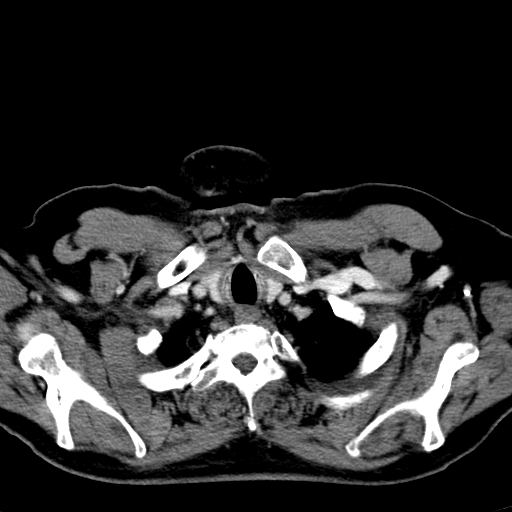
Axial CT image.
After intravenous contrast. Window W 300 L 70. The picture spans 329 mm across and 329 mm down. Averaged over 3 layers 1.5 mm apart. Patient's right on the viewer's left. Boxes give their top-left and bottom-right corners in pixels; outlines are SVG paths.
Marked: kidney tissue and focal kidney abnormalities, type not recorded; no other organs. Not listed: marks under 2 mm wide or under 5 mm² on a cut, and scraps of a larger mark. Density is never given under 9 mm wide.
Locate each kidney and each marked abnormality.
The slice lies above the level of the kidneys, by roughly 22 cm; no kidney tissue is cut.